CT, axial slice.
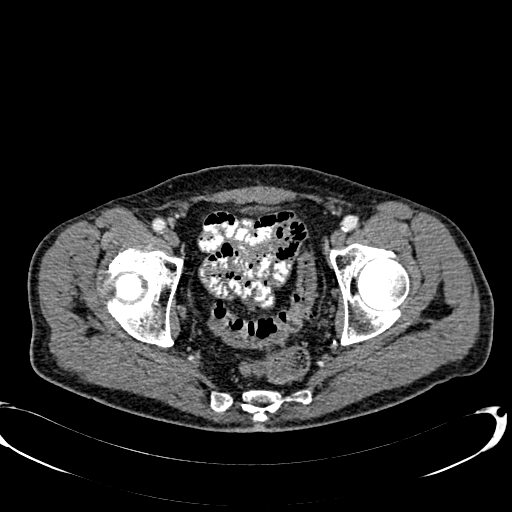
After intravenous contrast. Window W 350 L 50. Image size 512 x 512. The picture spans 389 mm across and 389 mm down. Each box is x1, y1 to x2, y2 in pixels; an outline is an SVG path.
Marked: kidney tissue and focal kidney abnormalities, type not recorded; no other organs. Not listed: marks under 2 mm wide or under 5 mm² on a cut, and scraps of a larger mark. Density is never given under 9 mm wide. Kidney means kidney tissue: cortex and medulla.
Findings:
The slice lies below the level of the kidney, by about 15 cm; no kidney tissue is cut.